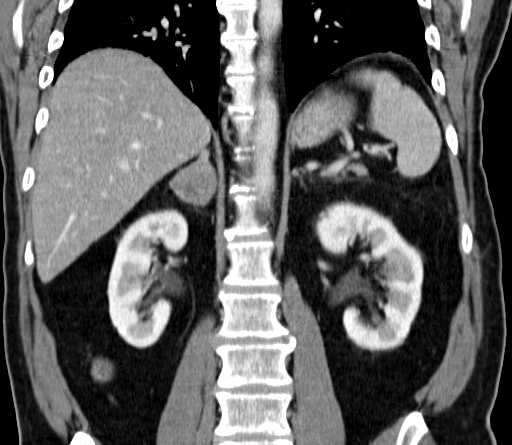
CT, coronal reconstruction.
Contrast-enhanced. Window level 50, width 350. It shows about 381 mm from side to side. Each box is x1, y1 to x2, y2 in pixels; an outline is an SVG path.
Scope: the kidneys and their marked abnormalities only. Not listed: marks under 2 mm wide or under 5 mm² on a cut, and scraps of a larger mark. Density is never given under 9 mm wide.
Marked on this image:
Right kidney x1=106 y1=211 x2=190 y2=351. Left kidney tissue: x1=315 y1=203 x2=425 y2=355.
No lesion is recorded in either kidney on this cut.